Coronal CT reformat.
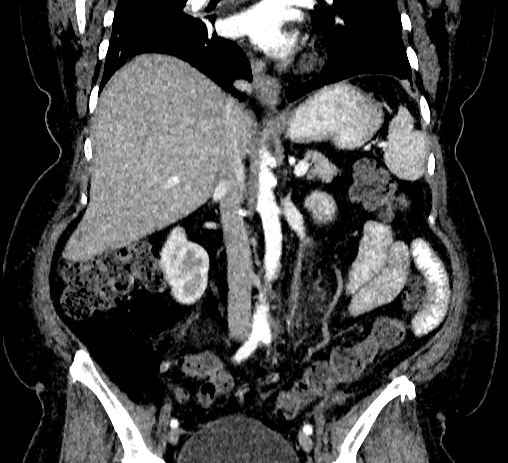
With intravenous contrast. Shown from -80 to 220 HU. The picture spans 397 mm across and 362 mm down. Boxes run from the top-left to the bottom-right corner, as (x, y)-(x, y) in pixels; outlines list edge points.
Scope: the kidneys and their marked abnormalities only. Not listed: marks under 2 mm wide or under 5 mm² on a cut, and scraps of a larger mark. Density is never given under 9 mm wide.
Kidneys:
Right kidney tissue: outline (179, 226) (186, 233) (186, 236) (190, 241) (204, 248) (209, 257) (209, 270) (207, 272) (207, 286) (205, 292) (201, 298) (191, 306) (184, 306) (175, 301) (172, 294) (172, 288) (166, 280) (165, 275) (160, 267) (161, 250) (170, 232) (175, 227). No left kidney on this image.
The right kidney shows no marked abnormality here.